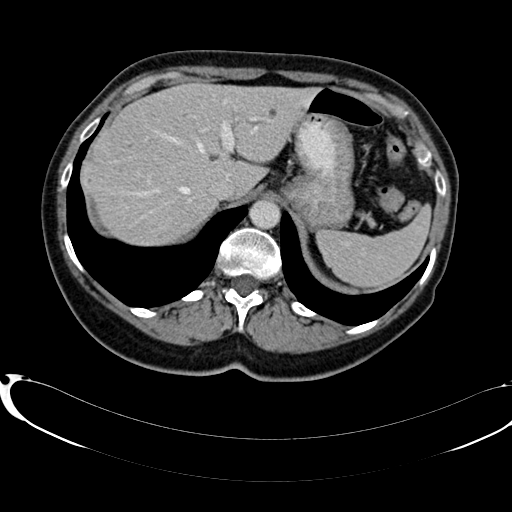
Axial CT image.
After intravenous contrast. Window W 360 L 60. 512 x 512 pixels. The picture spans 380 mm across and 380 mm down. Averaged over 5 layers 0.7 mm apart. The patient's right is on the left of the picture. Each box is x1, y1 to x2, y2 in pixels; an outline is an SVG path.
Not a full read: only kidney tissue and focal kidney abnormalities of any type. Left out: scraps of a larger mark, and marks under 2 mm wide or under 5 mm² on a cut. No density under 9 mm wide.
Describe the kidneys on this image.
This slice is roughly 3 cm above the level of the kidneys and shows no kidney.